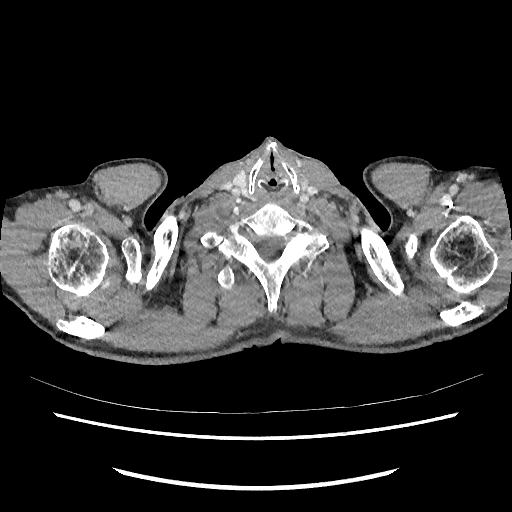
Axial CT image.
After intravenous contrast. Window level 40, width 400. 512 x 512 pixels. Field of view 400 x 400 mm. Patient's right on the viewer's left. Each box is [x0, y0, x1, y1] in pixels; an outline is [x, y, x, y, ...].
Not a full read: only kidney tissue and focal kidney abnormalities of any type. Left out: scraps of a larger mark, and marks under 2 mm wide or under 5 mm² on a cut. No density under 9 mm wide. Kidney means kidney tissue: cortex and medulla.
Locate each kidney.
No kidney is on this slice, which lies about 29 cm above the level of the kidneys.
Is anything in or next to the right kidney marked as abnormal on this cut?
No.
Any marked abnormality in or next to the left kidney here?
No.